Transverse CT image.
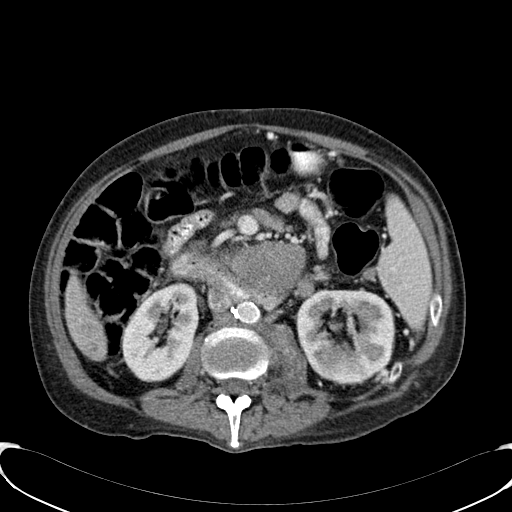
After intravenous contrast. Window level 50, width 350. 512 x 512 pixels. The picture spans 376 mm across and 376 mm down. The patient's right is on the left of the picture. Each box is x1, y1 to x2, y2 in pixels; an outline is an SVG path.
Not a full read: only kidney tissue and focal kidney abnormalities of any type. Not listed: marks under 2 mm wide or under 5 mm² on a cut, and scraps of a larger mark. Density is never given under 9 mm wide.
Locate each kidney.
Right kidney tissue: outline M173 284H186L190 286L193 289V292L197 298L198 325L196 331L193 334V343L183 364L172 374L158 381L142 380L136 376L132 369L129 367L125 358L124 360L123 337L125 331H127L129 321L134 316L142 303L156 292L166 289Z; the slice crosses its interpolar region. Left kidney tissue: outline M323 291H361L375 294L373 295L382 299L392 313V326L394 330V337L391 356L384 366L363 380L353 382L337 381L322 376L318 374L312 367L305 353L301 342V338L298 333V315L300 309L307 300L310 299L316 293H320Z.
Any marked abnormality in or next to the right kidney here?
No. The right kidney shows no marked lesion here.
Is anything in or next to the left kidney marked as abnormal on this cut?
No. No lesion is recorded in the left kidney on this cut.